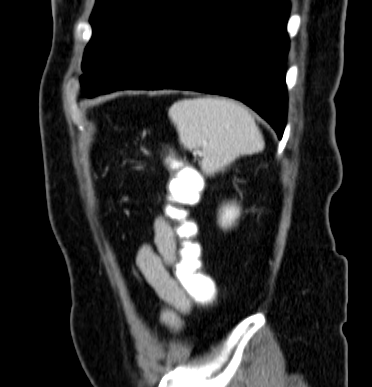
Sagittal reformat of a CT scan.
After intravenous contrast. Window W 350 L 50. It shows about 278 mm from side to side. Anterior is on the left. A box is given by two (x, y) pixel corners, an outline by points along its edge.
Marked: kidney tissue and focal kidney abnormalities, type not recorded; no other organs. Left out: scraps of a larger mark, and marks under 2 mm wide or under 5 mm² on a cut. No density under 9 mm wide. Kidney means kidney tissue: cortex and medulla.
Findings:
The left renal parenchyma is at (216, 202)-(243, 229).
No focal abnormality is marked in the left kidney on this image.